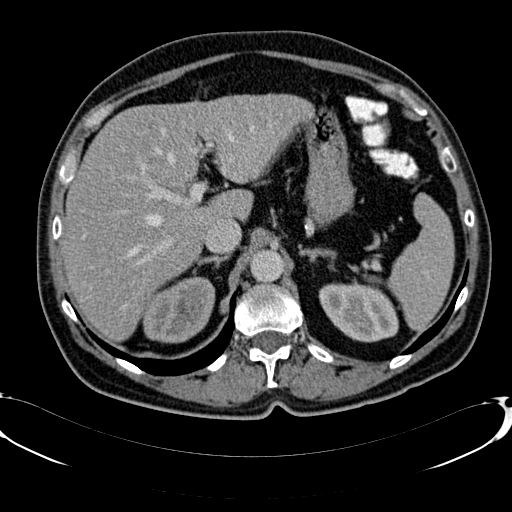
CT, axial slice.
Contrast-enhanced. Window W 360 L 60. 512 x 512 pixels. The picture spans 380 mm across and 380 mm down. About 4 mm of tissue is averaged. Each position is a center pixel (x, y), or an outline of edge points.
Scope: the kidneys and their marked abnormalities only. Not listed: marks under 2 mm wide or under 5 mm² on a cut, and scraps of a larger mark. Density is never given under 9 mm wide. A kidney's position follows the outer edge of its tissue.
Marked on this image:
Right kidney tissue: outline (187, 279) (206, 280) (214, 288) (215, 304) (206, 325) (195, 337) (183, 341) (183, 343) (163, 343) (150, 338) (147, 335) (144, 328) (144, 311) (152, 299) (158, 293); the slice crosses its upper pole. Left kidney tissue: outline (327, 284) (360, 284) (361, 286) (377, 288) (378, 290) (383, 292) (387, 296) (389, 301) (392, 303) (393, 308) (395, 309) (397, 320) (399, 321) (399, 329) (397, 330) (397, 333) (393, 337) (385, 338) (384, 340) (375, 342) (362, 342) (353, 340) (352, 338) (342, 333) (327, 317) (321, 305) (321, 300) (319, 299) (319, 291) (322, 287) (326, 286), cut through its upper pole.
No focal abnormality is marked in either kidney on this image.